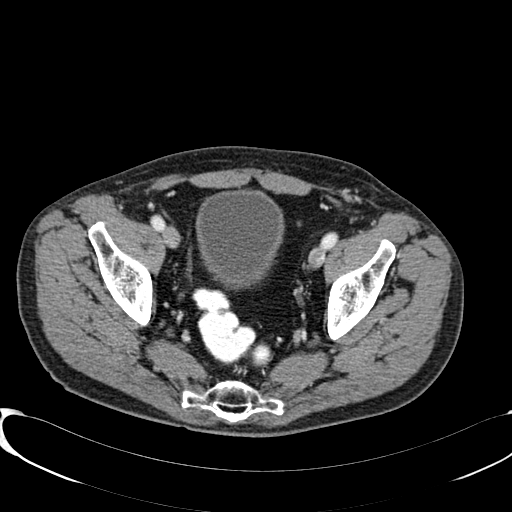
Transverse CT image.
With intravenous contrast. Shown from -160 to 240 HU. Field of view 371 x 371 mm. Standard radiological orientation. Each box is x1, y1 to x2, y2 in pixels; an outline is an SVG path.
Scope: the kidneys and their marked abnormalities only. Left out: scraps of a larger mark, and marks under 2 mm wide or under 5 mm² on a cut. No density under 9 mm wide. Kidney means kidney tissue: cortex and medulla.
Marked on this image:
This slice is roughly 14 cm below the level of the kidneys and shows no kidney.